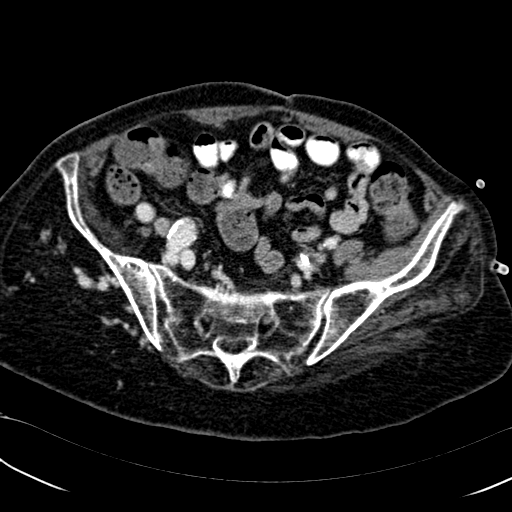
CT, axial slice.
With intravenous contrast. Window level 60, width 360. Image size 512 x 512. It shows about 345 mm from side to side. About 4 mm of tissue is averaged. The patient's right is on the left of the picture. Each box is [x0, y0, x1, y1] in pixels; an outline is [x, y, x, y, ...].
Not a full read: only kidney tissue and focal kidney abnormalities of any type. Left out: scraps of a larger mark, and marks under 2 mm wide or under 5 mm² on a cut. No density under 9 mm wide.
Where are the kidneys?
The slice lies below the level of the kidney, by about 10 cm; no kidney tissue is cut.
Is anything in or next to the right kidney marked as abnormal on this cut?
No.
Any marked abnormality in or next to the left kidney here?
No.